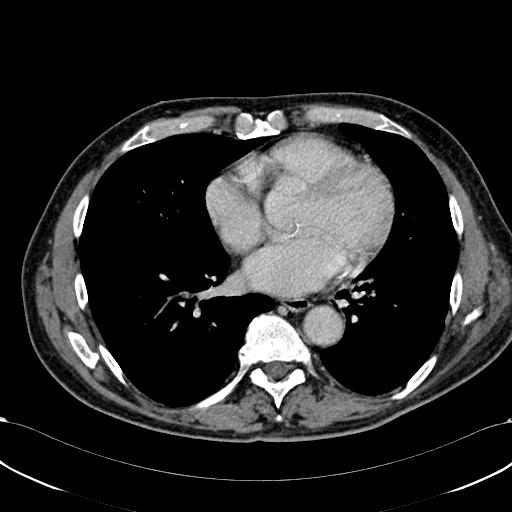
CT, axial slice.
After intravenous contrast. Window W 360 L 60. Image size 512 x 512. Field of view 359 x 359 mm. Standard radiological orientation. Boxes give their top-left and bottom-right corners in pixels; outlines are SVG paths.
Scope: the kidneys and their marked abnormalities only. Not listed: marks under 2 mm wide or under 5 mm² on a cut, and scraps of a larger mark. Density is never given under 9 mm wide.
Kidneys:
This slice is about 12 cm above the level of the kidneys and shows no kidney.